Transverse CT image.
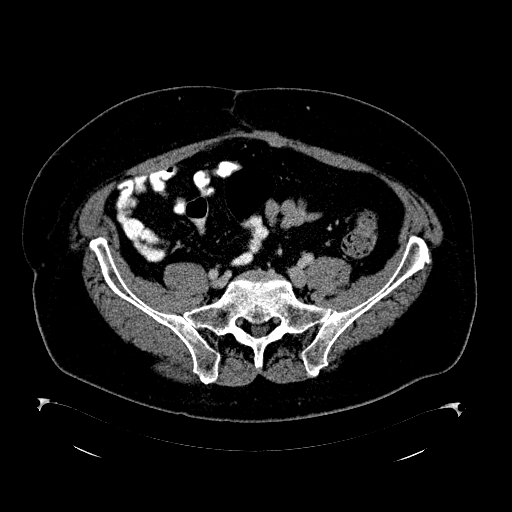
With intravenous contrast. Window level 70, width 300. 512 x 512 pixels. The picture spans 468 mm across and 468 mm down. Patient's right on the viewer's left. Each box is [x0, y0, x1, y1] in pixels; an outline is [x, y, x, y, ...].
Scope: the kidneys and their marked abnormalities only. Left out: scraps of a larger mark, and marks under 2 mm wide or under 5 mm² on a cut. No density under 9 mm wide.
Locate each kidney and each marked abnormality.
No kidney is on this slice, which lies roughly 10 cm below the level of the kidneys.